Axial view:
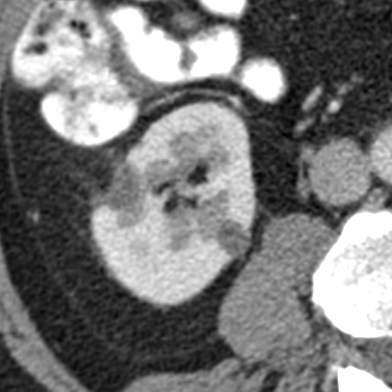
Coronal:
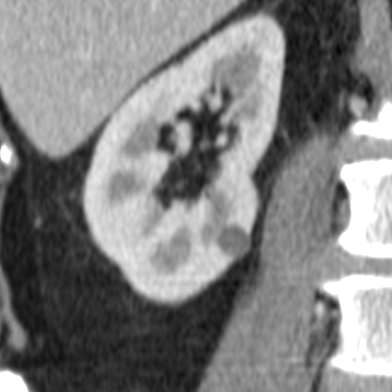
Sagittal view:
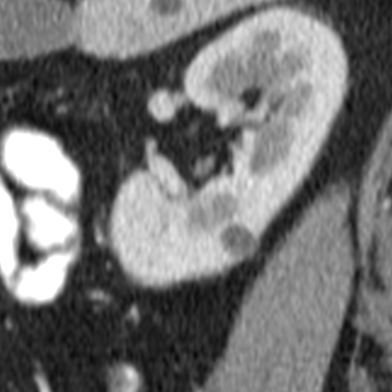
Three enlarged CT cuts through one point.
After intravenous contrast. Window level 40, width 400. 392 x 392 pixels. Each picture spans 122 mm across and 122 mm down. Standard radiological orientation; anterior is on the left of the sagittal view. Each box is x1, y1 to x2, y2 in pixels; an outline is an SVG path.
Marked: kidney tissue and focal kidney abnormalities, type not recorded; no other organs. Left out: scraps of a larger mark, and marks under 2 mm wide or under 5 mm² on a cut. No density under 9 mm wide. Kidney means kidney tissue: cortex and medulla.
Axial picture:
Right kidney tissue: outline M196 102H215L219 106L225 107L237 114L240 122L247 127V134L249 136V182L254 185V204L256 208L254 210V217L249 220L248 233L235 223H224L220 227V241L223 246L229 252L239 254L240 258L236 262H229L222 267L213 278V282L200 289L195 296L186 298L183 303L161 306L151 298L138 296L133 289L128 288L121 279L108 270L106 259L99 252L94 235L96 200L107 194L111 207L120 216L124 218H136L140 214V202L142 200L140 181L129 165L122 164L123 158L132 151L140 139L144 137L147 129L157 119H161L167 114H172L179 107Z.
| Finding and side | Description | Size on this cut | Attenuation | Position |
|---|---|---|---|---|
| abnormality, right kidney | lateral part | 17 by 11 mm | about 25 HU inside, lower than the kidney tissue beside it (about 150 HU) | x1=106 y1=163 x2=144 y2=220 |
| abnormality, right kidney | posteromedial part | 11 by 8 mm | - | x1=218 y1=221 x2=249 y2=256 |
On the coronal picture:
Right kidney tissue: outline M259 13H264L272 18L283 32L286 62L283 71V83L278 95V112L273 138L253 173L257 196L254 222L248 234L234 223H227L222 227L219 235L220 244L223 254L230 257V262L199 294L176 305L157 304L148 297L138 294L122 268L107 256L105 250L97 244L89 227L84 207V191L89 167L93 163L96 147L108 124L113 119L114 114L143 84L147 83L155 75L163 73L170 66L187 59L220 31L227 29L238 21H246Z.
| Finding and side | Description | Size on this cut | Attenuation | Position |
|---|---|---|---|---|
| abnormality, right kidney | medial part | 12 by 9 mm | - | x1=217 y1=221 x2=251 y2=259 |
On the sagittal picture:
Right kidney tissue: outline M279 6L295 7L300 11L308 12L315 20L322 22L326 29L334 36L344 56V91L341 104L335 113L334 120L328 129L321 149L312 163L311 169L293 192L292 196L276 211L261 236V242L255 243L245 226L241 223H231L226 227L223 234V242L230 253L236 257V262L225 266L212 275L195 276L179 284L168 285L162 289L138 284L128 277L112 245V219L118 192L123 187L124 182L135 171L146 170L151 172L160 182L163 192L169 197L183 198L202 188L206 181L215 179L225 170H229L232 167L235 147L244 134L246 125L238 121L221 122L212 113L204 112L198 108L186 94L185 82L187 70L201 50L221 38L227 31L250 19L260 11L270 10Z.
| Finding and side | Description | Size on this cut | Attenuation | Position |
|---|---|---|---|---|
| abnormality, right kidney | posterior part | 12 by 9 mm | - | x1=221 y1=221 x2=258 y2=259 |
The abnormality at x1=218 y1=221 x2=249 y2=256 (axial), x1=217 y1=221 x2=251 y2=259 (coronal) and x1=221 y1=221 x2=258 y2=259 (sagittal) is one and the same: right kidney, posteromedial part, at the junction of the lower pole and interpolar region, 9 x 10 x 11 mm (transverse x AP x craniocaudal).